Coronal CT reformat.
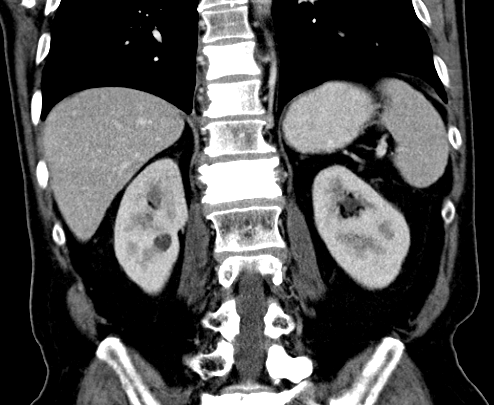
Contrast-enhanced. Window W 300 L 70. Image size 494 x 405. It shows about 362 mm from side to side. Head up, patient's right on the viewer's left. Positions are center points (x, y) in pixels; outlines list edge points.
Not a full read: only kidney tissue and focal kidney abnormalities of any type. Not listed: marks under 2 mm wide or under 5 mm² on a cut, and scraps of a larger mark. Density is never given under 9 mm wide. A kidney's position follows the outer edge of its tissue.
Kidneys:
Right kidney tissue: outline (163, 158) (173, 159) (179, 169) (189, 220) (177, 234) (179, 253) (169, 278) (165, 285) (158, 292) (150, 293) (137, 285) (127, 275) (118, 261) (114, 248) (114, 230) (120, 205) (129, 185) (148, 165). Left kidney tissue: outline (334, 165) (346, 167) (385, 198) (404, 218) (410, 230) (409, 250) (397, 276) (385, 288) (368, 288) (358, 283) (351, 277) (332, 256) (315, 226) (315, 214) (313, 206) (314, 181) (321, 170).
14 x 13 mm focal abnormality of the right kidney, medial interpolar region, at center (162, 242); about 10 HU inside, close to water in density.
No focal abnormality is marked in the left kidney on this image.